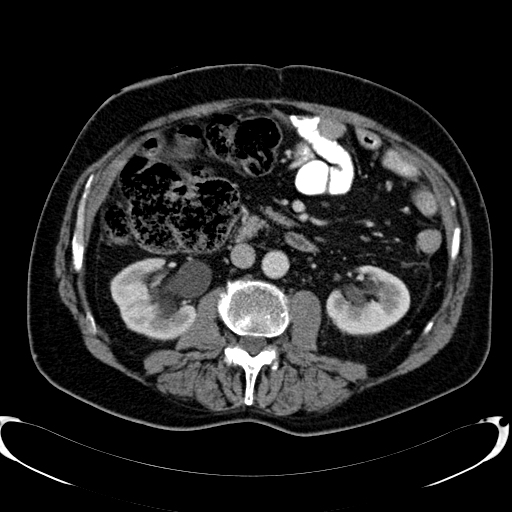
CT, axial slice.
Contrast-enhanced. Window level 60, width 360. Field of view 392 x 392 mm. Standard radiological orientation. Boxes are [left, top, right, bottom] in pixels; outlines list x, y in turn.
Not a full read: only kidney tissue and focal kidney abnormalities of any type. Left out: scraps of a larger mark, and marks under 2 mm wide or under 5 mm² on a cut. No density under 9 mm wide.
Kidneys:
Right kidney tissue: outline [146, 259, 162, 259, 165, 261, 162, 268, 154, 270, 153, 272, 147, 274, 144, 280, 142, 281, 146, 290, 148, 291, 150, 305, 156, 307, 157, 312, 165, 317, 173, 315, 184, 304, 193, 307, 196, 313, 195, 321, 178, 337, 172, 338, 171, 340, 161, 340, 160, 338, 146, 336, 145, 334, 138, 333, 135, 330, 128, 328, 123, 317, 121, 316, 121, 312, 118, 305, 112, 298, 112, 280, 118, 275, 121, 270, 126, 268, 127, 266]; the slice crosses its mid portion. Left kidney tissue: outline [364, 265, 376, 266, 377, 268, 383, 269, 386, 272, 393, 274, 399, 280, 404, 282, 410, 295, 409, 310, 397, 323, 395, 323, 387, 329, 382, 330, 381, 332, 372, 334, 351, 334, 344, 332, 343, 330, 338, 328, 330, 319, 327, 311, 327, 300, 329, 295, 334, 290, 340, 290, 347, 301, 352, 304, 369, 303, 372, 300, 376, 302, 379, 299, 379, 297, 377, 296, 377, 288, 367, 276, 355, 272, 355, 269, 357, 269, 359, 266].